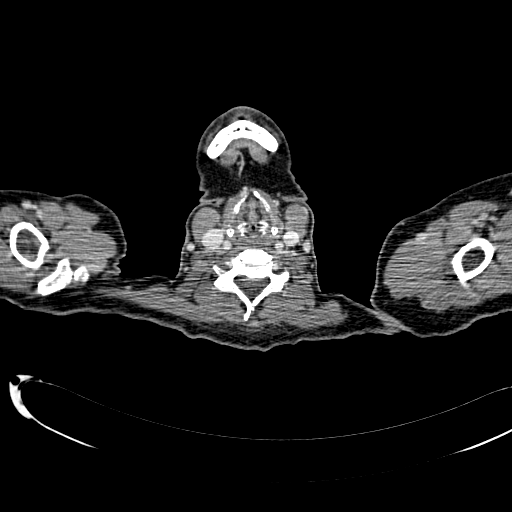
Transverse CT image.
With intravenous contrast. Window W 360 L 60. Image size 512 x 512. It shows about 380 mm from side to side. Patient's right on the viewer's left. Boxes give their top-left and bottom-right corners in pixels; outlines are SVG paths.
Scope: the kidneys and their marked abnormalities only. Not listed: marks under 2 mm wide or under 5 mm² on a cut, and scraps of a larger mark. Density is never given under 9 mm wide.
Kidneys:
No kidney is on this slice, which lies roughly 28 cm above the level of the kidneys.